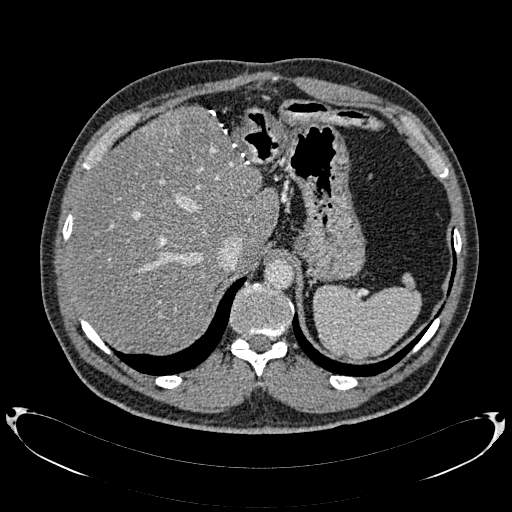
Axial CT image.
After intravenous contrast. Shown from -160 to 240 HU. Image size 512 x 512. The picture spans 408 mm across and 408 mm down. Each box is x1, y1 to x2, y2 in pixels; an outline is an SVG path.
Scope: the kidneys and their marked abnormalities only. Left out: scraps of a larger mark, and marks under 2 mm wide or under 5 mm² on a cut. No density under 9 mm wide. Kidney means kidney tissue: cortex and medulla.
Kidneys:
The slice lies above the level of the kidneys, by about 5 cm; no kidney tissue is cut.